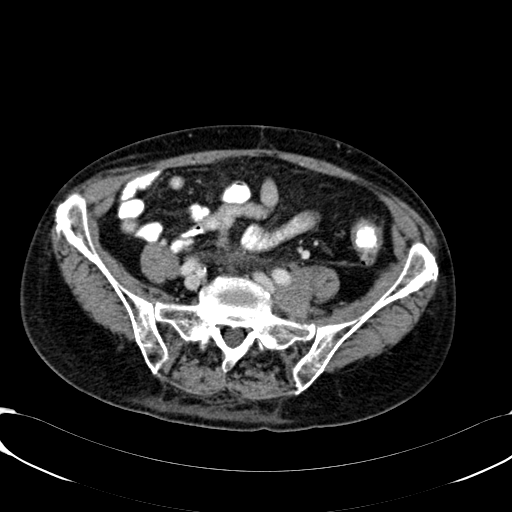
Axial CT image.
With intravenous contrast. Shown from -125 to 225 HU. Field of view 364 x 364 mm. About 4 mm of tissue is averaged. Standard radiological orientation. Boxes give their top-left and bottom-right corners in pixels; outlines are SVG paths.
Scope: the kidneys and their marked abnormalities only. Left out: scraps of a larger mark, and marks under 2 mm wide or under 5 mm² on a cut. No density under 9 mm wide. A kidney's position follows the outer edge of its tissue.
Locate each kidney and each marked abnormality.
The slice lies below the level of the kidneys, by roughly 5 cm; no kidney tissue is cut.